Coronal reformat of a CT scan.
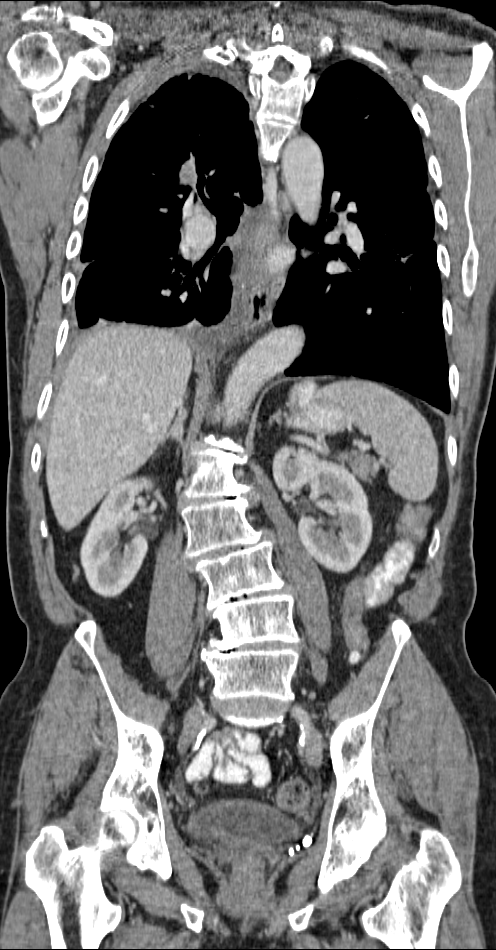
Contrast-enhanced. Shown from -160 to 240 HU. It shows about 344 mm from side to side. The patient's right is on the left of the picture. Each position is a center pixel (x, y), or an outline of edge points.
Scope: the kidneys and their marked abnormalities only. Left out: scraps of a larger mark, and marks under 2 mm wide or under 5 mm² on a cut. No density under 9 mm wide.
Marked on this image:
Right kidney tissue: outline (128, 480) (140, 480) (143, 484) (137, 490) (132, 508) (124, 514) (120, 522) (115, 533) (112, 550) (114, 552) (124, 552) (130, 541) (133, 539) (142, 539) (147, 541) (147, 552) (143, 557) (141, 565) (131, 584) (119, 595) (116, 595) (115, 597) (105, 597) (104, 595) (97, 593) (89, 584) (87, 572) (81, 558) (83, 541) (89, 533) (93, 521) (97, 516) (107, 496) (114, 490) (119, 483) (126, 482). Left kidney tissue: outline (285, 448) (290, 448) (296, 454) (304, 450) (306, 452) (309, 452) (315, 459) (322, 461) (328, 465) (338, 465) (343, 469) (347, 470) (364, 489) (364, 492) (367, 496) (369, 514) (371, 519) (369, 542) (357, 565) (346, 573) (331, 571) (327, 567) (322, 565) (313, 556) (302, 541) (302, 538) (299, 534) (298, 524) (308, 515) (313, 515) (318, 519) (325, 528) (337, 528) (339, 524) (331, 497) (328, 493) (321, 493) (319, 491) (315, 493) (308, 483) (307, 483) (300, 489) (297, 489) (296, 491) (283, 491) (276, 484) (273, 472) (273, 461) (276, 459) (276, 455).
No abnormality is recorded in either kidney on this cut.